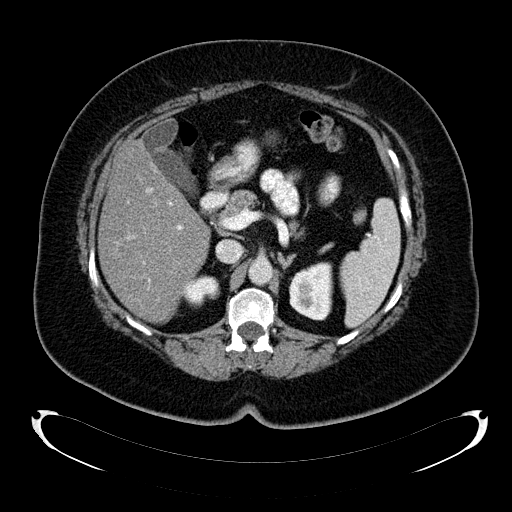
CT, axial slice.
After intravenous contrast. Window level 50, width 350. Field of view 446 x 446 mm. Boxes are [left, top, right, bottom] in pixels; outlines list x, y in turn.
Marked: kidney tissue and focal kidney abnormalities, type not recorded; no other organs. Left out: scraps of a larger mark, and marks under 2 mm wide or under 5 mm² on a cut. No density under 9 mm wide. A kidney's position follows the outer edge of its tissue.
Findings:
Right kidney tissue: outline [203, 277, 209, 277, 216, 279, 218, 284, 218, 294, 215, 297, 206, 296, 204, 298, 202, 304, 192, 304, 187, 300, 185, 293, 186, 287, 197, 279], cut through its upper pole. Left kidney tissue: outline [319, 263, 328, 263, 332, 267, 332, 303, 331, 311, 329, 312, 327, 317, 323, 320, 314, 320, 302, 315, 292, 307, 292, 305, 290, 304, 290, 285, 292, 284, 292, 281, 296, 273, 306, 270, 310, 266]; the slice crosses its upper pole.
Focal abnormality of the left kidney, posteromedial part, 12 by 11 mm, at [298, 295, 314, 309]; mean about 70 HU, lower than the kidney tissue beside it (about 165 HU).
The right kidney shows no marked focal abnormality here.